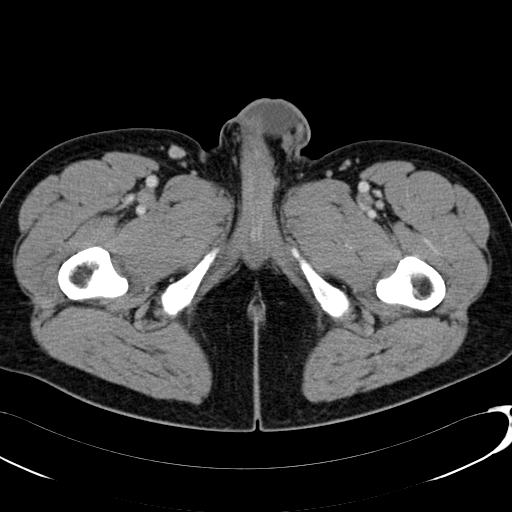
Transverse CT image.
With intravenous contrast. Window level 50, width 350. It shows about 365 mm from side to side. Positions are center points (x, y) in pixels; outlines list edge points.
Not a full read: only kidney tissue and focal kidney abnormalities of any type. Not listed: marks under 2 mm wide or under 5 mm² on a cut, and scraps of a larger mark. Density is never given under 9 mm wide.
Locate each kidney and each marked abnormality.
The slice lies below the level of the kidneys, by about 27 cm; no kidney tissue is cut.